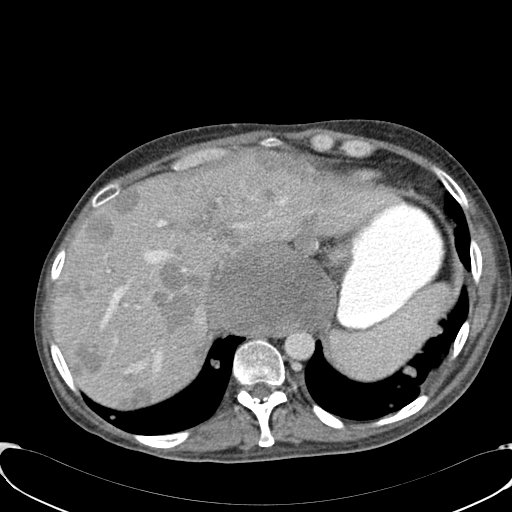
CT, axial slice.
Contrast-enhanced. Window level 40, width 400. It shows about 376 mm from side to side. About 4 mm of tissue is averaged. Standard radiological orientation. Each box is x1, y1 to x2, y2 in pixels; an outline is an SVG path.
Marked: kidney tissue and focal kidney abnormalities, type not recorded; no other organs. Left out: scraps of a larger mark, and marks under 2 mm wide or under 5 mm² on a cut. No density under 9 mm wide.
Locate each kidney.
This slice is about 5 cm above the level of the kidneys and shows no kidney.
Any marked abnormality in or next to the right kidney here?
No.
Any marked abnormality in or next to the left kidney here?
No.